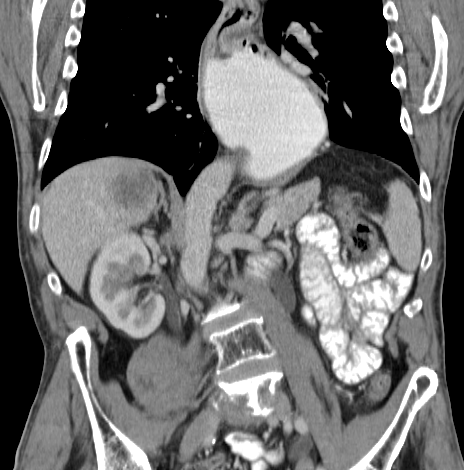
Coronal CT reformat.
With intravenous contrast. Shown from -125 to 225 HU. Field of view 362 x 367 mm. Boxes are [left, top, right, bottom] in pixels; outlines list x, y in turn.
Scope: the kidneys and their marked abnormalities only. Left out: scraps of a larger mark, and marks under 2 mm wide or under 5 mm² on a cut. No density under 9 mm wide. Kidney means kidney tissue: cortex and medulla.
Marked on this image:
Right kidney [88, 232, 167, 341]. No left kidney on this image.
The right kidney shows no marked abnormality here.